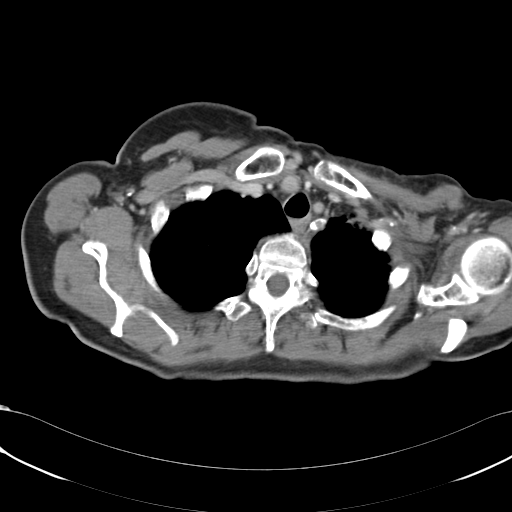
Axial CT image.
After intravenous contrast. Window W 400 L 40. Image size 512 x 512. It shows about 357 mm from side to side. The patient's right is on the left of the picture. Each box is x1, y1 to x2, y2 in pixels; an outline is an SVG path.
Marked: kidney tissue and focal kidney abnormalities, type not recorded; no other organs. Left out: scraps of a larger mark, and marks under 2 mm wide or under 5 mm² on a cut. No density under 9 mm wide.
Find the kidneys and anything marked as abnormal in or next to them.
This slice is about 26 cm above the level of the kidneys and shows no kidney.